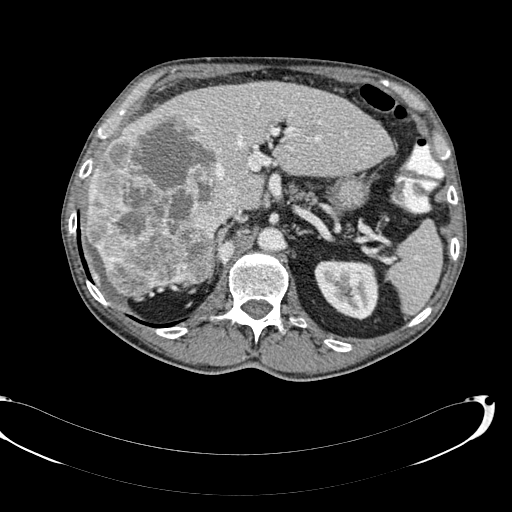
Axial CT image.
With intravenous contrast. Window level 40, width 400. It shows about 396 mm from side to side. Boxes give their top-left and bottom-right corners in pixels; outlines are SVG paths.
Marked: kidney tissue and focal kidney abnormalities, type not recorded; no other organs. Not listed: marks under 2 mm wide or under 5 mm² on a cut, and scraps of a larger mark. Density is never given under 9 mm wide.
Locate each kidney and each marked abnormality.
No right kidney on this image. The left renal parenchyma is at x1=313 y1=259 x2=380 y2=321, cut through its upper pole.
The left kidney shows no marked abnormality here.